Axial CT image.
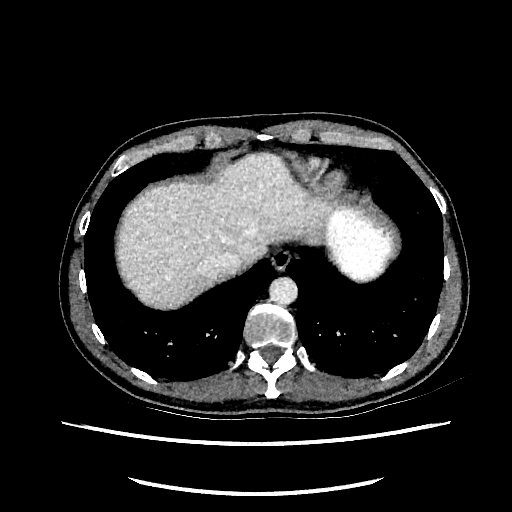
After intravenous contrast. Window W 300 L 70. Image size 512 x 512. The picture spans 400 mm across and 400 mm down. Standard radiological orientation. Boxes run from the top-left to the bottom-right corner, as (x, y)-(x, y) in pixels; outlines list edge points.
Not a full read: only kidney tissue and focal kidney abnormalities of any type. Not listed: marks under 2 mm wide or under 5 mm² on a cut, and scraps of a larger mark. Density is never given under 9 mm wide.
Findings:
This slice is roughly 5 cm above the level of the kidneys and shows no kidney.